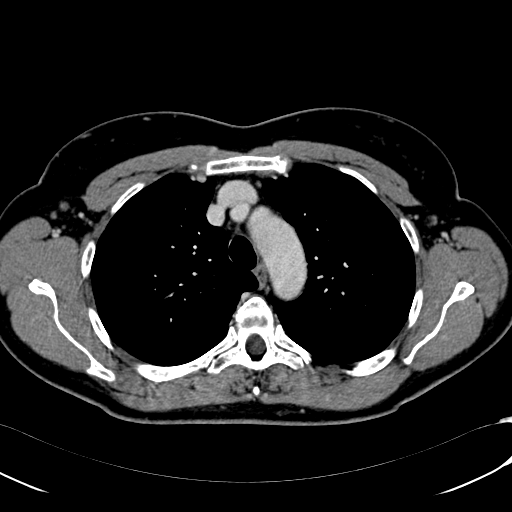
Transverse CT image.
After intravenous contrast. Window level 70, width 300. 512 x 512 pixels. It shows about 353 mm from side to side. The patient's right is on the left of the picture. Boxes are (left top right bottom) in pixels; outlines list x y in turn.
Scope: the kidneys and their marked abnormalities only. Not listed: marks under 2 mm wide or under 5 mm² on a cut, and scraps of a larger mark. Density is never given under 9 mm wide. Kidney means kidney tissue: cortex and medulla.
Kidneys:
The slice lies above the level of the kidneys, by roughly 20 cm; no kidney tissue is cut.